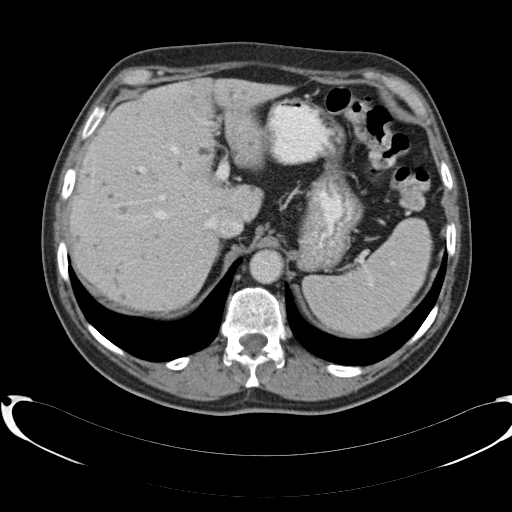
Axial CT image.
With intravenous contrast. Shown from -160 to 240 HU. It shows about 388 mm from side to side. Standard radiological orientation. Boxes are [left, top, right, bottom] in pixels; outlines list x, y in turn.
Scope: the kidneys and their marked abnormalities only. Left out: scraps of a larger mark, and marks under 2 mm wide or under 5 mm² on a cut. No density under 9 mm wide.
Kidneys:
The slice lies above the level of the kidneys, by about 3 cm; no kidney tissue is cut.